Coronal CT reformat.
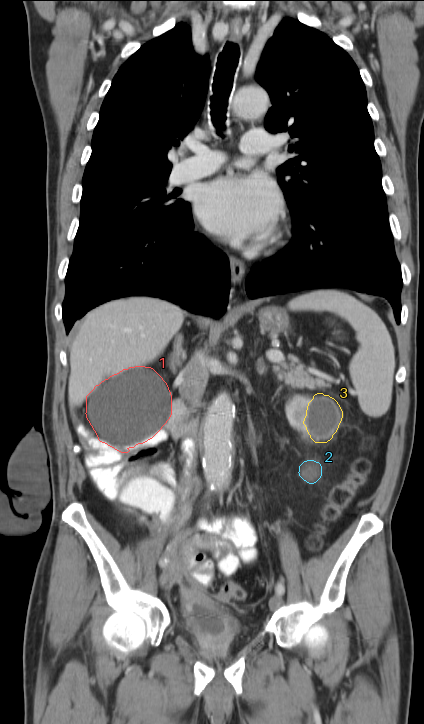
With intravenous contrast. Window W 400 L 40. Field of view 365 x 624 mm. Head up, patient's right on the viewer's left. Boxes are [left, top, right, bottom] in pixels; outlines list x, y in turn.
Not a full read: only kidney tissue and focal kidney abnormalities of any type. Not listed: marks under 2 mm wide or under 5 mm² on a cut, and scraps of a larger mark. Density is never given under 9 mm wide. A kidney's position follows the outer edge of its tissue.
No right kidney tissue is outlined on this cut, only the abnormality. Left kidney tissue: outline [294, 396, 314, 397, 314, 400, 310, 404, 308, 417, 306, 419, 305, 422, 312, 435, 313, 441, 308, 441, 306, 439, 303, 439, 302, 435, 292, 428, 289, 419, 287, 417, 285, 410, 285, 403, 289, 397].
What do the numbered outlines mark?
1. 75 mm abnormality of the right kidney, mean about 15 HU, close to water in density.
2. 18 mm abnormality of the left kidney, lower pole, about 20 HU inside, near water density.
3. Abnormality of the left kidney, lateral part, 40 mm, about 20 HU inside, near water density.